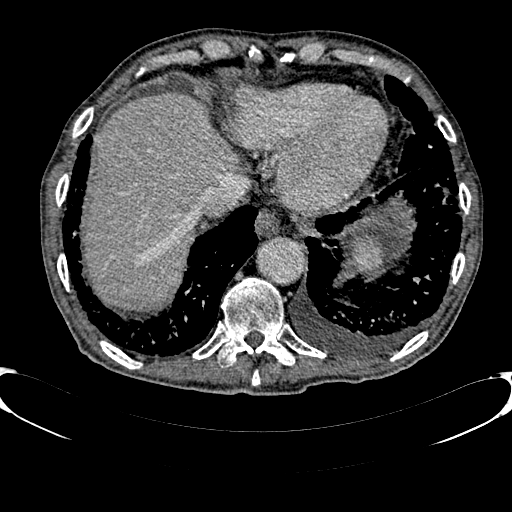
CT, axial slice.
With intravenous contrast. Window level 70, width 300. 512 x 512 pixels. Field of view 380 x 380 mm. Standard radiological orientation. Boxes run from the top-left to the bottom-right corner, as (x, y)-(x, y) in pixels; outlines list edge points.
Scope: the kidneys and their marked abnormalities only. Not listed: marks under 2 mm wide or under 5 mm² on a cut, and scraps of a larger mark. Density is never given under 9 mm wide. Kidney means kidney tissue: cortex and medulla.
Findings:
The slice lies above the level of the kidneys, by roughly 3 cm; no kidney tissue is cut.